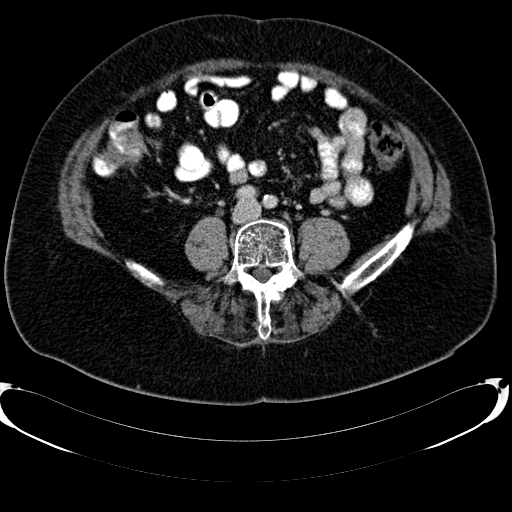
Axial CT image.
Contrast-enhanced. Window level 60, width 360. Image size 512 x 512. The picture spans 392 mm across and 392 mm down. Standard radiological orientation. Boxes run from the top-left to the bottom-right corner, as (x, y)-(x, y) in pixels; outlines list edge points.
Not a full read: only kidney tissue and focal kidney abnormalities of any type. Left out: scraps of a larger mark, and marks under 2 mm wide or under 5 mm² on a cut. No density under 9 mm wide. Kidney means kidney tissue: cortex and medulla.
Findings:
This slice is less than 3 cm below the level of the kidneys and shows no kidney.